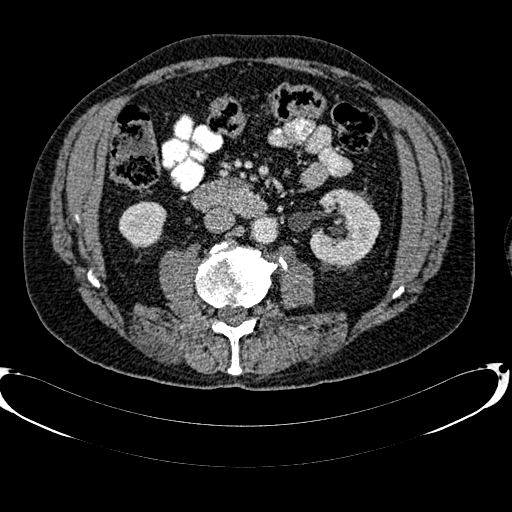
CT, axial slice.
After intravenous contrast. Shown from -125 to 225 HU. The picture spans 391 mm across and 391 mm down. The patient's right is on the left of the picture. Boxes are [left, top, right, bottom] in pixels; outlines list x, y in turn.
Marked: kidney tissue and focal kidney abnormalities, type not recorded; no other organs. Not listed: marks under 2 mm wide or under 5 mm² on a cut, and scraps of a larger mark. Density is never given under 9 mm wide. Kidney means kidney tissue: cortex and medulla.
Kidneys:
Right kidney [118, 200, 168, 248], cut through its lower third. Left kidney tissue: [308, 188, 382, 268].
Lesion of the left kidney, at [318, 235, 332, 246]; only its edge is cut here.
No lesion is recorded in the right kidney on this cut.